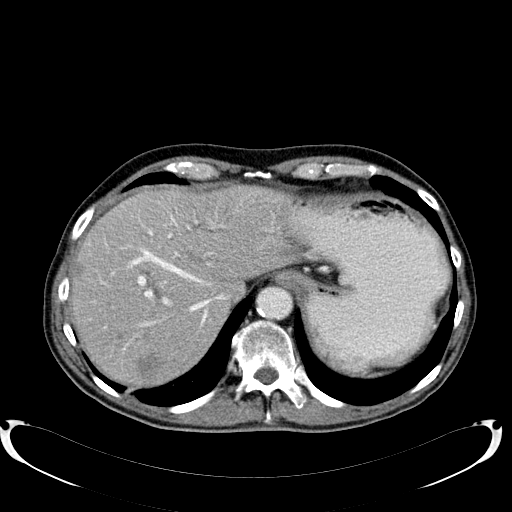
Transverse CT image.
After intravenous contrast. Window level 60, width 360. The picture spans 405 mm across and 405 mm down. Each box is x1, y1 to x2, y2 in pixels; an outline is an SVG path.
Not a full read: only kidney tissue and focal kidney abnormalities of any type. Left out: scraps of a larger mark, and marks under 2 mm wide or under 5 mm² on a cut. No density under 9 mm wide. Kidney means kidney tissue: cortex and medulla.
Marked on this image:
The slice lies above the level of the kidney, by about 5 cm; no kidney tissue is cut.